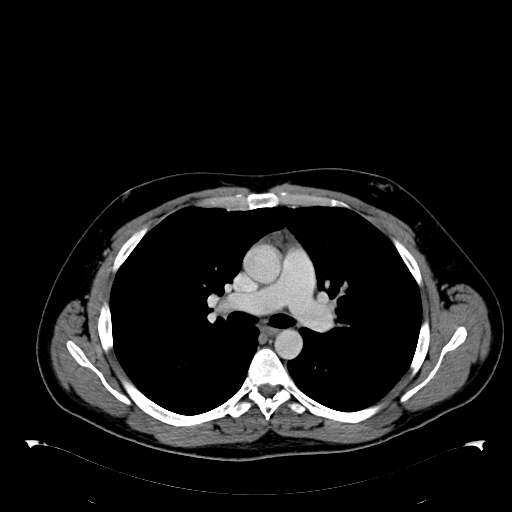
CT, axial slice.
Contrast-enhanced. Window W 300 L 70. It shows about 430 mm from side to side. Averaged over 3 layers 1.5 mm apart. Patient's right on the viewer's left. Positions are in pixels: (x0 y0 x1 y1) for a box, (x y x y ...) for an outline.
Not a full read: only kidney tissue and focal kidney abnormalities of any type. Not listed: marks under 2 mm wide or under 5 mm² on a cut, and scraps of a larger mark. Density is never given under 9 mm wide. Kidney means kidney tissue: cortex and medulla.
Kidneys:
The slice lies above the level of the kidneys, by roughly 17 cm; no kidney tissue is cut.